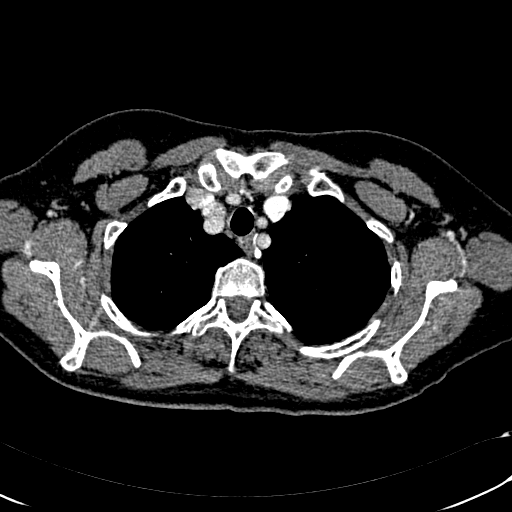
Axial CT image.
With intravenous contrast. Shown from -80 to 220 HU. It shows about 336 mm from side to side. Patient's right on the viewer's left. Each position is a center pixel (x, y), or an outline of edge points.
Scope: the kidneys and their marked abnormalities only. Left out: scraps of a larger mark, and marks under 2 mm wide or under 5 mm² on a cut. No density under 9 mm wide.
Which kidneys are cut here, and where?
No kidney is on this slice, which lies roughly 23 cm above the level of the kidneys.
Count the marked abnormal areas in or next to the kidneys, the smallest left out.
None.